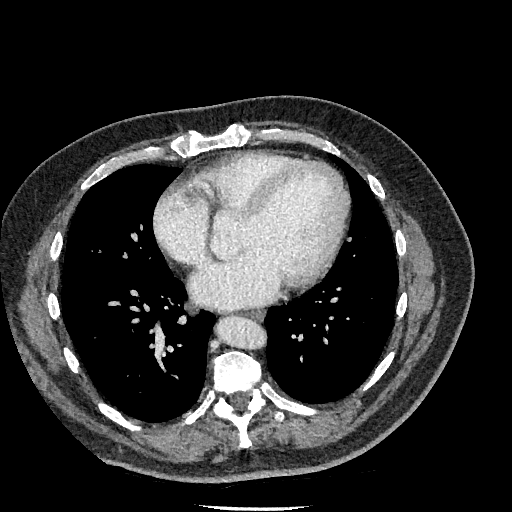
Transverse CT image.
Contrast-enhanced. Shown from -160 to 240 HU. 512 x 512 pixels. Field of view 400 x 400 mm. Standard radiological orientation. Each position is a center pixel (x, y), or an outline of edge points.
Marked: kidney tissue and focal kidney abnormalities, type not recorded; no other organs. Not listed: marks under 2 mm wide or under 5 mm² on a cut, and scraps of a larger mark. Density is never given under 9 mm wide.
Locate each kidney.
This slice is roughly 7 cm above the level of the kidney and shows no kidney.
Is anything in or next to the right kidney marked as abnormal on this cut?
No.
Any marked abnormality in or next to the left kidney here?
No.